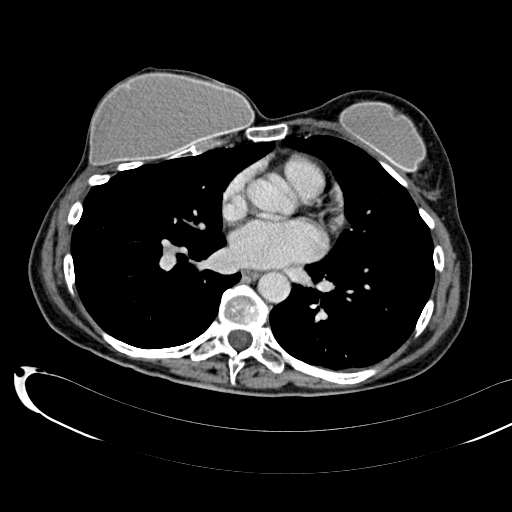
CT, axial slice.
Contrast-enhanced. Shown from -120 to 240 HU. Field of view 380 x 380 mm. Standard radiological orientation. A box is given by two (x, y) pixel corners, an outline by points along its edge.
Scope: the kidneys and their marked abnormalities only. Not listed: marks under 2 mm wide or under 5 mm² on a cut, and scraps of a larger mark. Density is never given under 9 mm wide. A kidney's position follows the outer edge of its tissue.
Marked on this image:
No kidney is on this slice, which lies roughly 9 cm above the level of the kidneys.